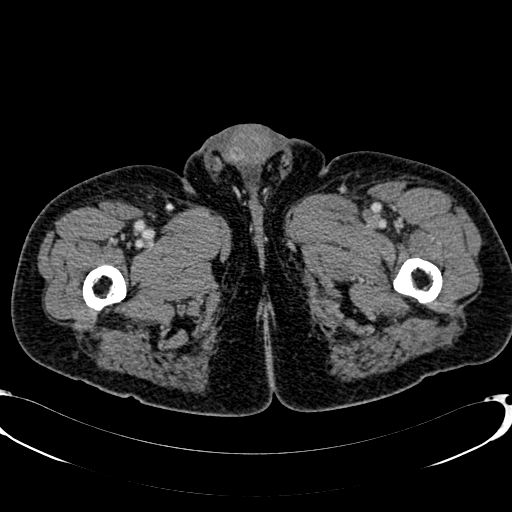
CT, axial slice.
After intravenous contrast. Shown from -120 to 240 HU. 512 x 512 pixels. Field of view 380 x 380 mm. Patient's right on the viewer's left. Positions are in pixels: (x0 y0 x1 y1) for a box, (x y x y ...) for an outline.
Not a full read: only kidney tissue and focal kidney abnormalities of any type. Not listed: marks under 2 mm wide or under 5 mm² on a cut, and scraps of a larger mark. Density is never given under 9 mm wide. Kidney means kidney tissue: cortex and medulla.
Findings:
No kidney is on this slice, which lies roughly 25 cm below the level of the kidneys.